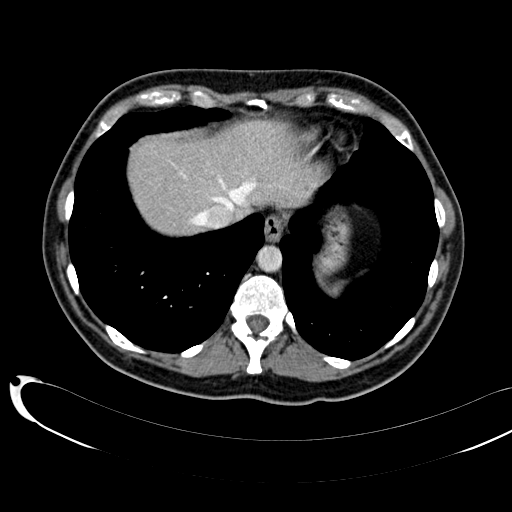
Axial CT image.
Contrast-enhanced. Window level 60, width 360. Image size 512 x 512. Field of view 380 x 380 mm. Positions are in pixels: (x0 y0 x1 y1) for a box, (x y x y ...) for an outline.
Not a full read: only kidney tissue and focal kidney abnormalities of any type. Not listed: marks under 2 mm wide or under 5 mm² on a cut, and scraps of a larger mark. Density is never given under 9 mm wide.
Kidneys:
The slice lies above the level of the kidneys, by about 4 cm; no kidney tissue is cut.